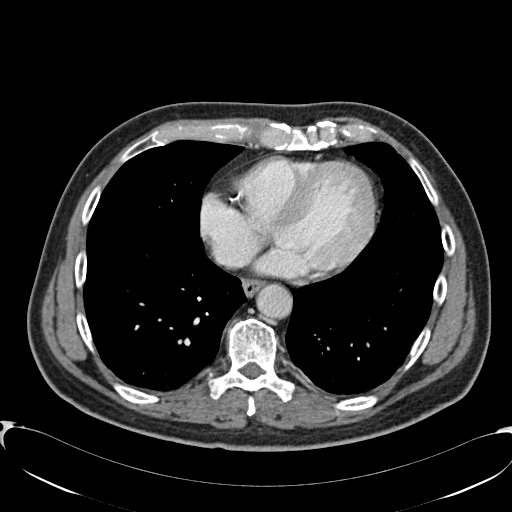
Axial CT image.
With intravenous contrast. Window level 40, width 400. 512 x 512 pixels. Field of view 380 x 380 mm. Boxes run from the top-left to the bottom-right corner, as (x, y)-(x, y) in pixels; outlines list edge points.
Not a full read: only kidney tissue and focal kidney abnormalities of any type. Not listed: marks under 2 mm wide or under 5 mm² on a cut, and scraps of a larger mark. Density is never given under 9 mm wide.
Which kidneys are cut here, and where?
No kidney is on this slice, which lies about 8 cm above the level of the kidney.
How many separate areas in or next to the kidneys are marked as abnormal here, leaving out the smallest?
None.